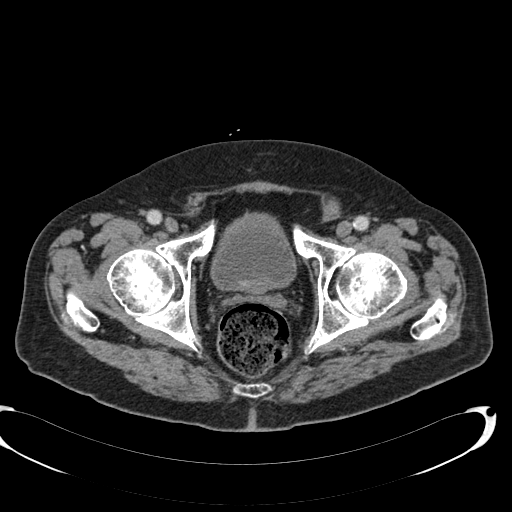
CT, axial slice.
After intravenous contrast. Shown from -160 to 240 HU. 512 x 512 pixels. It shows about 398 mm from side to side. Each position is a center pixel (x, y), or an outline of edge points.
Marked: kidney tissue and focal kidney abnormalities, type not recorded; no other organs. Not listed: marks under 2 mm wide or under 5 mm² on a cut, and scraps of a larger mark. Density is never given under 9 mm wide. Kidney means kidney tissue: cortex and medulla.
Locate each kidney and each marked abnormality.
This slice is roughly 19 cm below the level of the kidneys and shows no kidney.